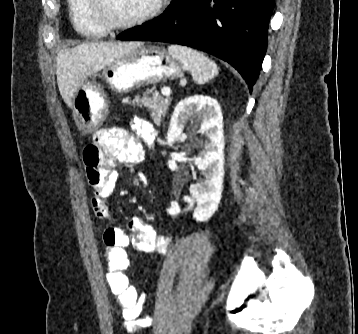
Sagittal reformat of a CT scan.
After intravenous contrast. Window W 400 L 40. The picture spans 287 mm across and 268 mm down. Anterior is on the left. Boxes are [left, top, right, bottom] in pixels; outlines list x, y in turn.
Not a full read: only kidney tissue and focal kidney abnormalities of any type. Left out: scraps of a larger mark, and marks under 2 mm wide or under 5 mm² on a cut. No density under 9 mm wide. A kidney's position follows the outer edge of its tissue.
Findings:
Left kidney [164, 93, 227, 224].
No abnormality is recorded in the left kidney on this cut.